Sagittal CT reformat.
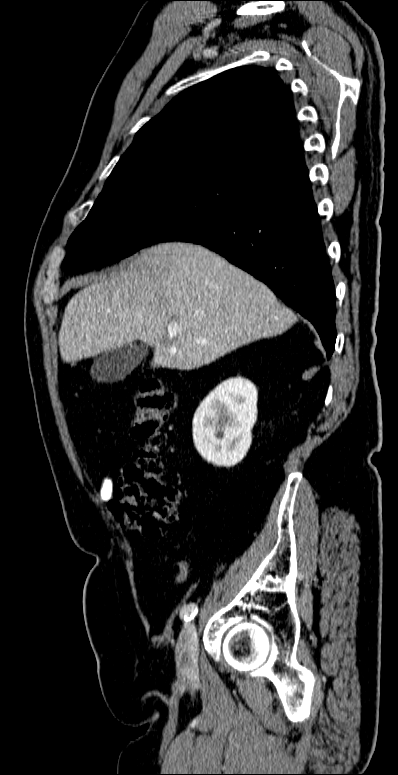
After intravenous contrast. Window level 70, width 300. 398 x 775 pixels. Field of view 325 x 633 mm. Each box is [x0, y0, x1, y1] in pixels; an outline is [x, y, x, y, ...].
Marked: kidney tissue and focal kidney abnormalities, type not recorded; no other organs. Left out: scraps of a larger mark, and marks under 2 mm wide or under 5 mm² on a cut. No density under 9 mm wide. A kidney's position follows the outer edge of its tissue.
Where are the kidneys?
Right kidney tissue: outline [232, 378, 242, 378, 244, 380, 248, 380, 256, 388, 256, 417, 252, 430, 252, 441, 250, 443, 247, 454, 236, 465, 215, 465, 208, 461, 202, 454, 200, 454, 198, 448, 195, 445, 193, 432, 194, 417, 196, 410, 203, 400, 222, 382, 230, 380].
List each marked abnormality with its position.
Lesion of the right kidney, 7 x 6 mm, at [215, 431, 225, 440].